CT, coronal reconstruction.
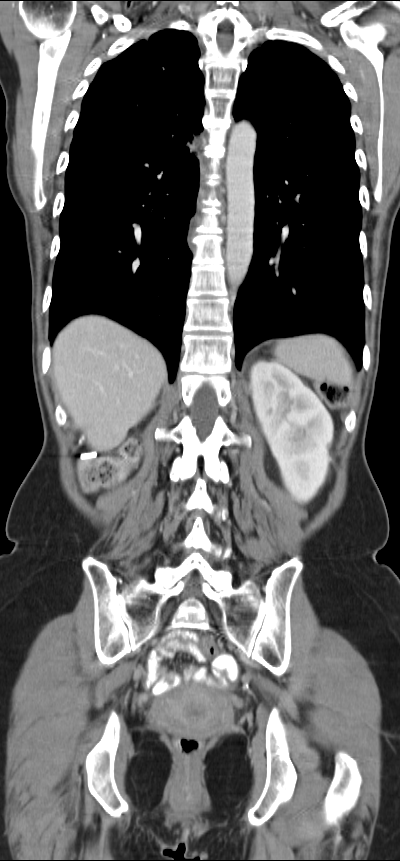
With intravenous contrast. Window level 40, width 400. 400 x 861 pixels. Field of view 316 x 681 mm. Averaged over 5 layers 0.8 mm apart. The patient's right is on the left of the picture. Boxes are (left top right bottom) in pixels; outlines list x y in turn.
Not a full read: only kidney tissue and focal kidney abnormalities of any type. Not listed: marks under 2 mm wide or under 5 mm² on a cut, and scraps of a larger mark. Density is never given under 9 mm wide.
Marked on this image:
The right kidney is absent. Left kidney (249 359 335 504).
6 x 5 mm focal abnormality of the left kidney, lateral part, at (325 441 333 450).